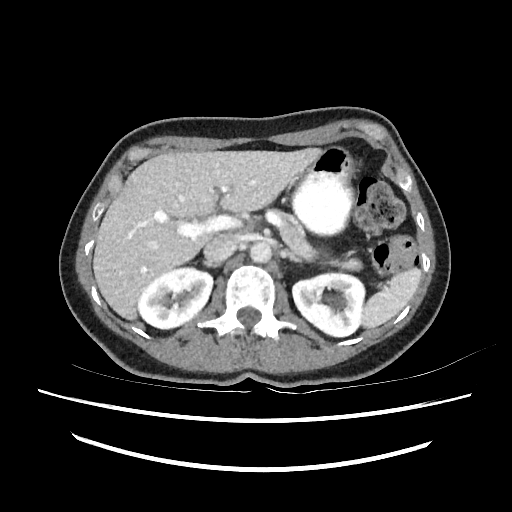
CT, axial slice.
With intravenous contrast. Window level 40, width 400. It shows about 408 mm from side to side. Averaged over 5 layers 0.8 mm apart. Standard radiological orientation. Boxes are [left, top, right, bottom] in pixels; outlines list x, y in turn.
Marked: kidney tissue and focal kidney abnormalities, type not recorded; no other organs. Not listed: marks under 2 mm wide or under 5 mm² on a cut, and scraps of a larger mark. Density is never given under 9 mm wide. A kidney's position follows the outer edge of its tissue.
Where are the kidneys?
Right kidney [137, 266, 215, 332], at the level of its upper third. Left kidney tissue: [291, 271, 367, 340].
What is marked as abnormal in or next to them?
No focal abnormality is marked in either kidney on this image.